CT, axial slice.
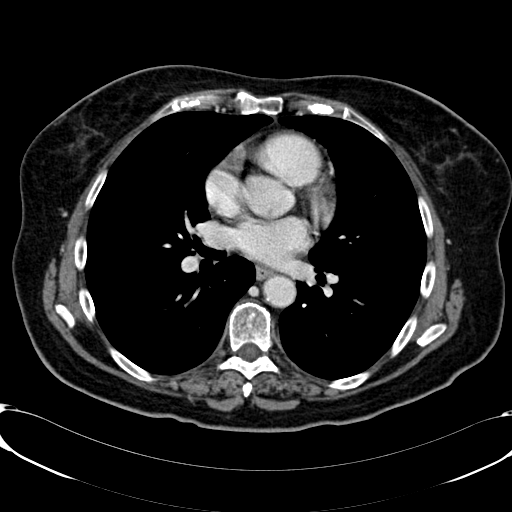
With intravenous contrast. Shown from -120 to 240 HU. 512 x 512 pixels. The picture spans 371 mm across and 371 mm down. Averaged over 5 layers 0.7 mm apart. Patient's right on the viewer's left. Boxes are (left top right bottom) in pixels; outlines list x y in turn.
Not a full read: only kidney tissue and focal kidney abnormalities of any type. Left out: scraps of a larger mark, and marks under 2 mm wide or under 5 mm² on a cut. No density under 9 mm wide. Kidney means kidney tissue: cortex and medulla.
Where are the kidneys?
The slice lies above the level of the kidneys, by about 10 cm; no kidney tissue is cut.
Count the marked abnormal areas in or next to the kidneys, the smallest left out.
None.